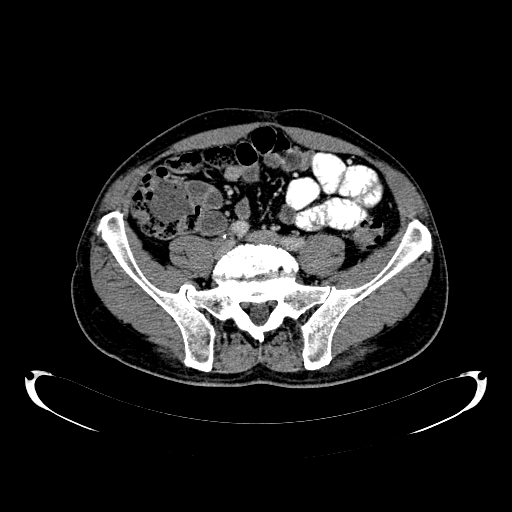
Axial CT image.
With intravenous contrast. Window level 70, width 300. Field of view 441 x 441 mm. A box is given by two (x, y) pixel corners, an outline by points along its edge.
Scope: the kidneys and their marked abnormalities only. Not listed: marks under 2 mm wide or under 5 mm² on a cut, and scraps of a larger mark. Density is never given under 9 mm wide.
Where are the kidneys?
This slice is roughly 5 cm below the level of the kidneys and shows no kidney.
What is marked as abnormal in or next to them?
None.